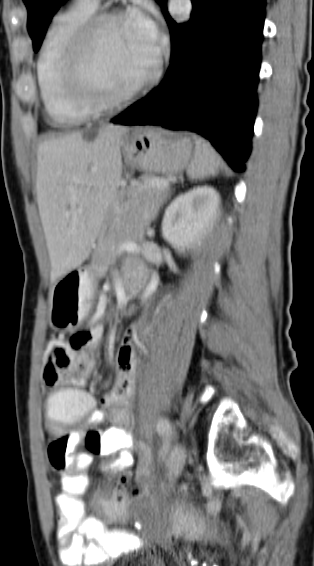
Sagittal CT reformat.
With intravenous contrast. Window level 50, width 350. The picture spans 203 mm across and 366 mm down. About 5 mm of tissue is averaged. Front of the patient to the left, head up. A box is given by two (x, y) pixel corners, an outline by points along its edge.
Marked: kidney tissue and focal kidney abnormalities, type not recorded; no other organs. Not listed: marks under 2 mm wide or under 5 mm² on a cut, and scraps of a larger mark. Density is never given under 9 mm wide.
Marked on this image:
The left renal parenchyma is at (160, 184)-(222, 256).
No focal abnormality is recorded in the left kidney on this cut.